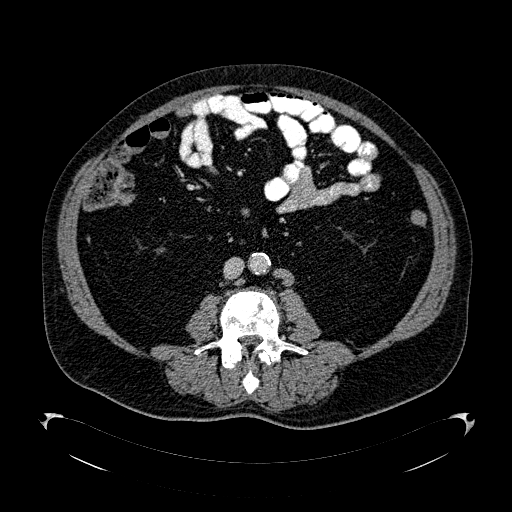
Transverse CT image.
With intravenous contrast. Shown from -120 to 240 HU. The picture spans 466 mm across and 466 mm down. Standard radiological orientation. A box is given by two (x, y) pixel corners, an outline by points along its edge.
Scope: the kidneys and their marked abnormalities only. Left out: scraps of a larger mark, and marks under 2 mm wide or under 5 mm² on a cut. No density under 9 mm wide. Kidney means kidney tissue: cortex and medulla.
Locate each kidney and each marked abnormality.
The slice lies below the level of the kidneys, by less than 3 cm; no kidney tissue is cut.